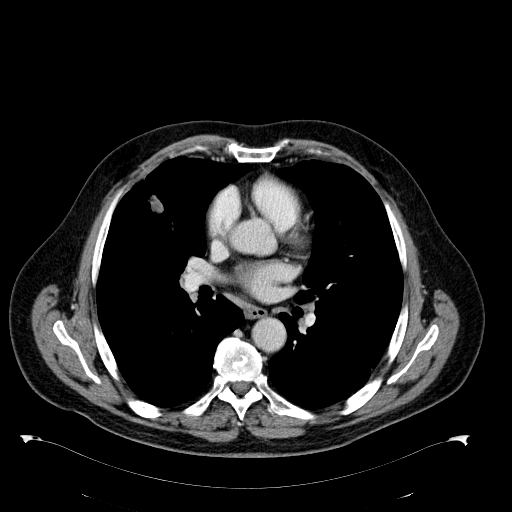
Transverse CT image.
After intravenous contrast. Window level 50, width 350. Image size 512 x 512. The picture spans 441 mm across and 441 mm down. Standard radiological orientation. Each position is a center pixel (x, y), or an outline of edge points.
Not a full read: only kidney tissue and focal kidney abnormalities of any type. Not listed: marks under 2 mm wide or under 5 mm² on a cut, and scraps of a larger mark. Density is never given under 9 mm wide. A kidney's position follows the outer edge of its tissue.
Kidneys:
No kidney is on this slice, which lies about 11 cm above the level of the kidneys.